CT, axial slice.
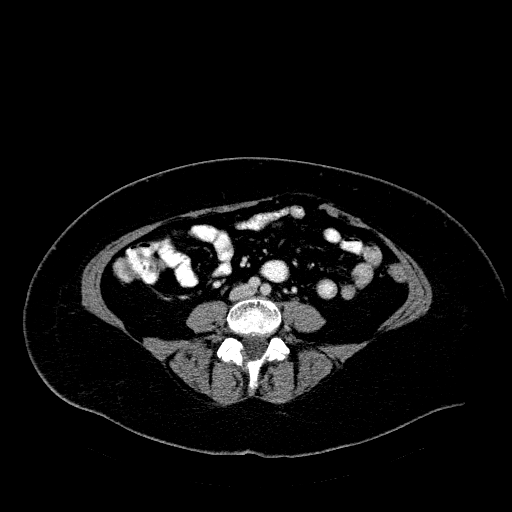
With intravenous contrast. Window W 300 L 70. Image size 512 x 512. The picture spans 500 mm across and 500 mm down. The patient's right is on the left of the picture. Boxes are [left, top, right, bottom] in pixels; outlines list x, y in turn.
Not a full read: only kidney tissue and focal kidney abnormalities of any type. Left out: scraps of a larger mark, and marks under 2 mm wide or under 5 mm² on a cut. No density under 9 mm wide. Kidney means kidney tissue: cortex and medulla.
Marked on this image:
No kidney is on this slice, which lies about 4 cm below the level of the kidneys.